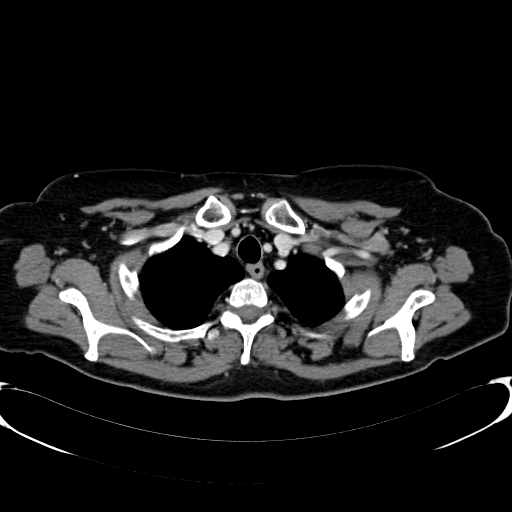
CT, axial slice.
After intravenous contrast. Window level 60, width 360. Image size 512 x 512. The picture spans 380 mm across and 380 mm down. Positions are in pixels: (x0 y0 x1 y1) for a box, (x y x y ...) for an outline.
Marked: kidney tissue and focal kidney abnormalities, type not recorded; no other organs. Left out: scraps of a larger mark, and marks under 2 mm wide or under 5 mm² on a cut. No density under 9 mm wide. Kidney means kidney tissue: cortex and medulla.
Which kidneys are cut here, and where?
This slice is about 24 cm above the level of the kidney and shows no kidney.
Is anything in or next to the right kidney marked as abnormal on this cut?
No.
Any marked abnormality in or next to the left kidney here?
No.